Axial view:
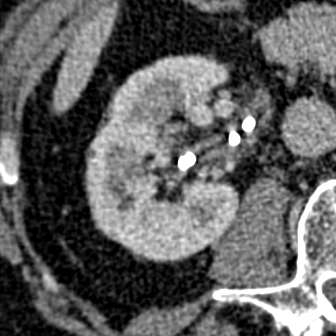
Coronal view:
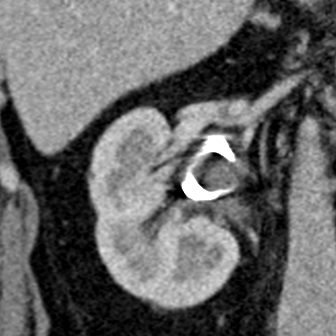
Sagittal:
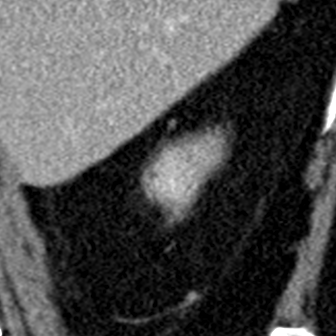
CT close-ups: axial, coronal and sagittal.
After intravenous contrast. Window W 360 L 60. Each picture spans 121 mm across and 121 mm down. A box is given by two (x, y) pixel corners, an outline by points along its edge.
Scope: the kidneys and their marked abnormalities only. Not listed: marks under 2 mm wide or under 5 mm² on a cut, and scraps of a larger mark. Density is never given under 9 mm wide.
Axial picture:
Right kidney (83, 53)-(242, 266), at the level of its interpolar region.
- Right renal abnormality, at (82, 145)-(98, 160); smaller than 5 mm in this plane.
- Right renal abnormality, at (111, 184)-(127, 194); smaller than 5 mm in this plane.
- Right renal abnormality, at (115, 195)-(135, 213); only its edge is cut here.
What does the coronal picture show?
Right kidney (86, 102)-(242, 312).
- Right renal abnormality, at (83, 169)-(99, 183); under 5 mm on this cut.
- Abnormality of the right kidney, at (114, 197)-(126, 210); seen only at its margin on this cut.
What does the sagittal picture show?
Right kidney tissue: (143, 135)-(228, 221).
- Right renal abnormality, at (146, 170)-(160, 182); smaller than 5 mm in this plane.
Axial (82, 145)-(98, 160), coronal (83, 169)-(99, 183) and sagittal (146, 170)-(160, 182) show the same abnormality: right kidney, lateral interpolar region, axial size under 5 mm.